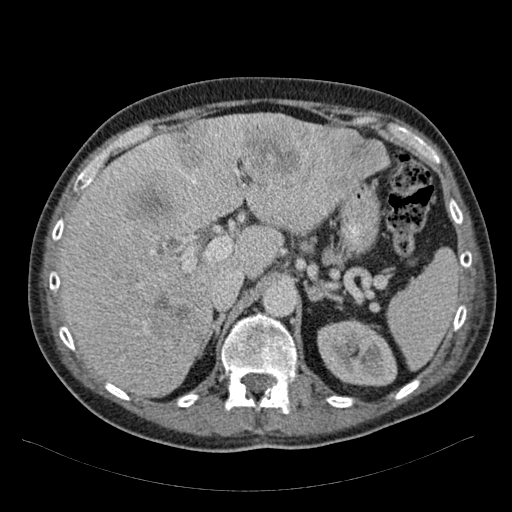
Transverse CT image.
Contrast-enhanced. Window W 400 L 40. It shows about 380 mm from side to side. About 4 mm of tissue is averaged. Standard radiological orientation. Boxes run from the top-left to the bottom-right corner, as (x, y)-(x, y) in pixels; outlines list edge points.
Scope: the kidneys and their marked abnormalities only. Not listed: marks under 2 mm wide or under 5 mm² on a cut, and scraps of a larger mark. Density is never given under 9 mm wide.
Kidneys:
The right kidney is not seen on this cut. Left kidney (315, 318)-(398, 388), at the level of its upper third.
The left kidney has an abnormality of 17 by 11 mm, lateral part, at (360, 345)-(381, 366); mean about 35 HU, lower than the kidney tissue beside it (about 85 HU).